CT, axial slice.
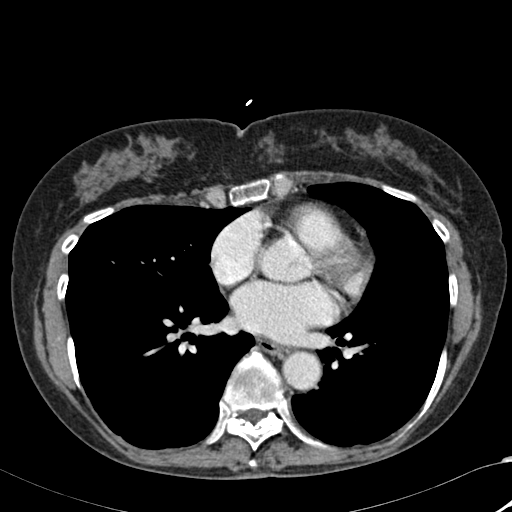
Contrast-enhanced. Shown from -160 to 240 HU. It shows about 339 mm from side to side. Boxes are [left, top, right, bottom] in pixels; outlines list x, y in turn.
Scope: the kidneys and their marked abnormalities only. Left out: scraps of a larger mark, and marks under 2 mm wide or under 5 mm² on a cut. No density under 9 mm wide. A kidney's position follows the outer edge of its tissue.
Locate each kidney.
This slice is about 10 cm above the level of the kidney and shows no kidney.
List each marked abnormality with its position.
None.